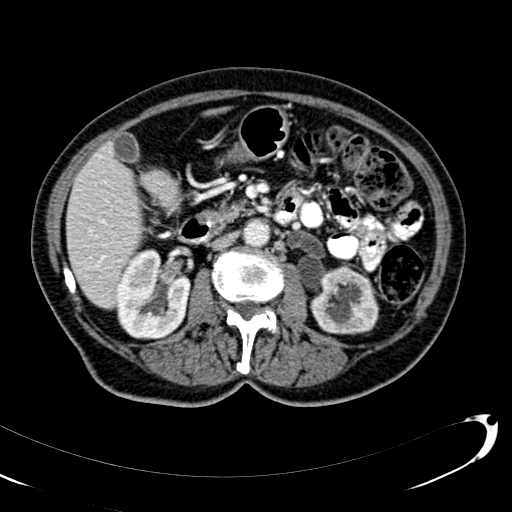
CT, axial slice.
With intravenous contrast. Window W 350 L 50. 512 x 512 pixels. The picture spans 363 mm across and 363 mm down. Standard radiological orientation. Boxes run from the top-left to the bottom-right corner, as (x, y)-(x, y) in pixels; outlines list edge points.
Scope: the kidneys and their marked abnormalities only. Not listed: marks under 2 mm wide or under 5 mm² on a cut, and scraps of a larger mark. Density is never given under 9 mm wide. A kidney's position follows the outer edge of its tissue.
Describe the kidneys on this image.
The right renal parenchyma is at (112, 248)-(192, 342). Left kidney tissue: (310, 265)-(380, 335).
No focal abnormality is marked in the left kidney on this image.